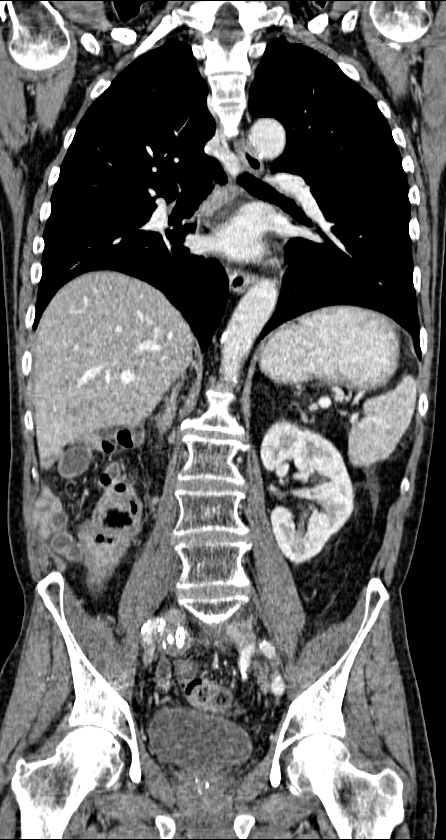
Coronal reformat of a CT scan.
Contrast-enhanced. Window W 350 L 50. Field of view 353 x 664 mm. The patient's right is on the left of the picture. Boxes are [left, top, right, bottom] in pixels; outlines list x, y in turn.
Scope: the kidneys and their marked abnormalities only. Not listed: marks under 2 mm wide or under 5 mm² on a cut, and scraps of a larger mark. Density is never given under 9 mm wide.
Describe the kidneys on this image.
The right renal fossa holds no kidney. Left kidney tissue: outline [278, 421, 288, 421, 302, 429, 308, 429, 313, 432, 317, 432, 329, 440, 342, 455, 347, 473, 350, 476, 353, 489, 353, 510, 351, 516, 345, 525, 335, 535, 332, 536, 323, 547, 323, 549, 316, 556, 311, 558, 309, 561, 306, 561, 302, 565, 295, 565, 285, 556, 272, 529, 271, 514, 274, 511, 274, 509, 279, 506, 288, 508, 293, 514, 295, 529, 297, 531, 306, 531, 308, 529, 308, 520, 313, 512, 321, 512, 323, 510, 322, 505, 317, 501, 317, 494, 321, 490, 321, 487, 325, 482, 329, 482, 331, 481, 326, 476, 322, 476, 316, 470, 310, 470, 308, 468, 295, 466, 292, 459, 290, 459, 284, 465, 276, 470, 266, 470, 261, 459, 262, 440, 271, 425].
- The left kidney has a focal lesion of 16 x 12 mm, middle third, at [309, 469, 332, 486]; attenuation near 10 HU, darker than the nearby kidney tissue (about 175 HU).